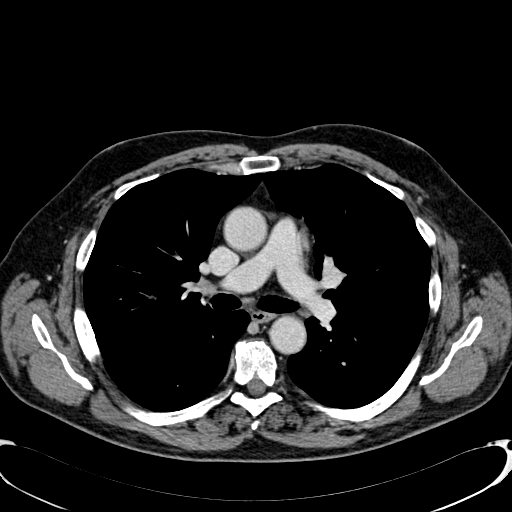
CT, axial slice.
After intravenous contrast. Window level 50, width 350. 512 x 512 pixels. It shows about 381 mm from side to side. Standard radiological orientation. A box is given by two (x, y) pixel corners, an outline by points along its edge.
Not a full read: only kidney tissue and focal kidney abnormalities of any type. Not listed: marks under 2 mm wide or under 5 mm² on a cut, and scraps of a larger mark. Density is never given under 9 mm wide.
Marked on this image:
The slice lies above the level of the kidneys, by about 18 cm; no kidney tissue is cut.